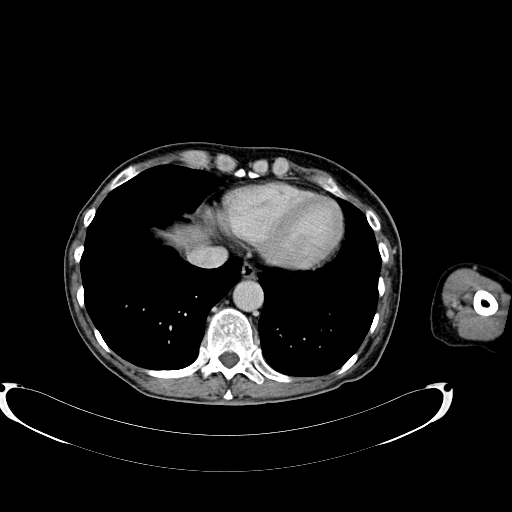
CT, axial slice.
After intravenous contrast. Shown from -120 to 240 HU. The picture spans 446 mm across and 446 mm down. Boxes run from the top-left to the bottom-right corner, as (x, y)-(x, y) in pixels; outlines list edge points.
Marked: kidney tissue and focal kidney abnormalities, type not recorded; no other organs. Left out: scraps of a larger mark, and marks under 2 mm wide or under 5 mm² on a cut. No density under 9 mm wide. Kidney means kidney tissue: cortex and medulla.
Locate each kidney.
No kidney is on this slice, which lies roughly 6 cm above the level of the kidneys.
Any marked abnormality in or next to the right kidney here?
No.
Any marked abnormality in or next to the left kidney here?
No.